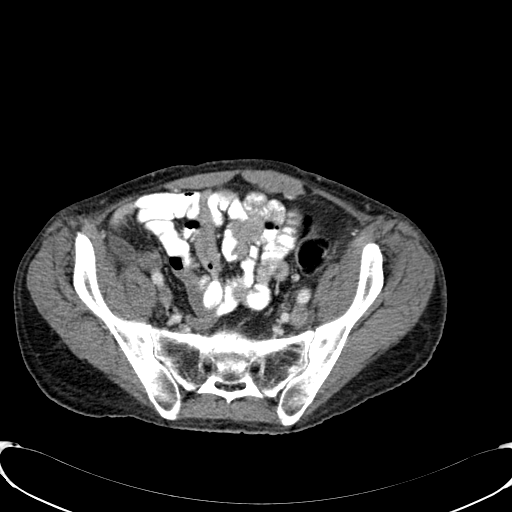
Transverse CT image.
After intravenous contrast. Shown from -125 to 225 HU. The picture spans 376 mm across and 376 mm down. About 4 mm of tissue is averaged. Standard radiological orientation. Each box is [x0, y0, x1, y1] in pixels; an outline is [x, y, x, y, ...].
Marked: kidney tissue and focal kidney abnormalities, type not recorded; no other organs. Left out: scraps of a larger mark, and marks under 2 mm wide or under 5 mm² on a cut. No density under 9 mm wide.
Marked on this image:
The slice lies below the level of the kidneys, by about 9 cm; no kidney tissue is cut.